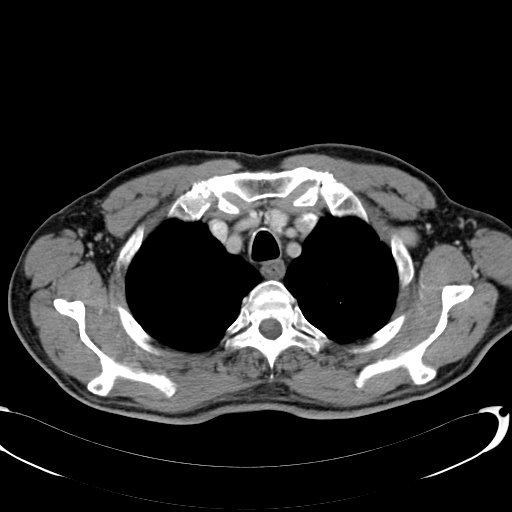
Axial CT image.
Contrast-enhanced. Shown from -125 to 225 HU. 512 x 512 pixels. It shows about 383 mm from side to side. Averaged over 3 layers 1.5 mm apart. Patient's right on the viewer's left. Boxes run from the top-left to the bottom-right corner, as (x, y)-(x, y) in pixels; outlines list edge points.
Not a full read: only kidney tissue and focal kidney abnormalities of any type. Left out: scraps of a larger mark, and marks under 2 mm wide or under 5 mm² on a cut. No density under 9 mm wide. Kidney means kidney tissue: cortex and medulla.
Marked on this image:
No kidney is on this slice, which lies about 27 cm above the level of the kidneys.